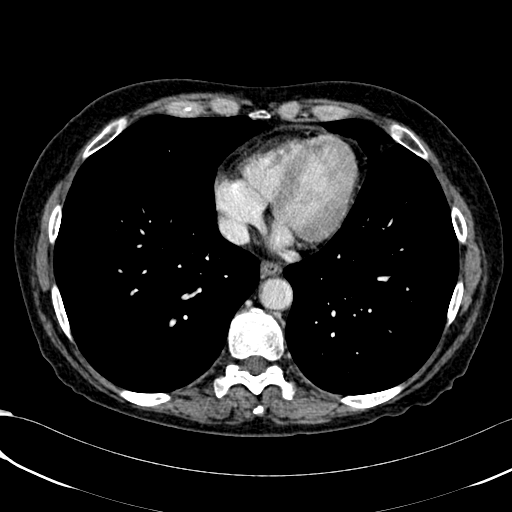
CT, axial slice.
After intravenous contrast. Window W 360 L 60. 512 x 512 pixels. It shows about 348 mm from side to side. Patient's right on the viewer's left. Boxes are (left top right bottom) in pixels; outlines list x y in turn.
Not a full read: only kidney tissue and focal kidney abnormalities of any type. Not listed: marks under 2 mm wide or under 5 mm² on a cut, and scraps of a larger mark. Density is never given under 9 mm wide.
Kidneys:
This slice is roughly 8 cm above the level of the kidneys and shows no kidney.